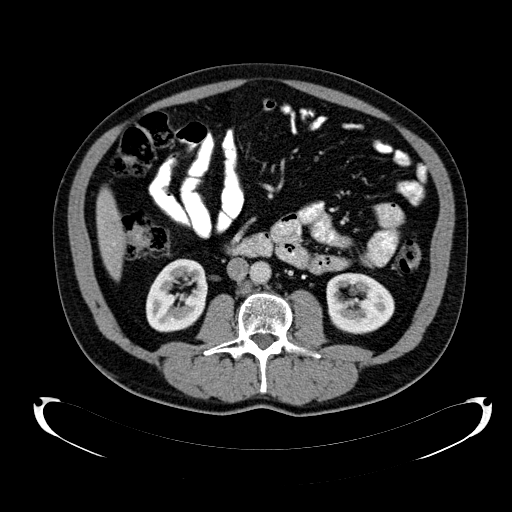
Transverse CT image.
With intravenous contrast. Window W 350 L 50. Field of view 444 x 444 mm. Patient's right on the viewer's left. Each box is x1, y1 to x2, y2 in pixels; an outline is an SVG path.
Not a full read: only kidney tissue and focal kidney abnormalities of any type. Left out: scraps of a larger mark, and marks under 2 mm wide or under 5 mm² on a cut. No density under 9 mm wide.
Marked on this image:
Right kidney tissue: outline M179 259L194 260L198 262L203 268L207 283L205 307L200 317L189 327L181 330H176L173 332L159 331L153 328L147 319V296L150 287L162 270L167 265Z. Left kidney tissue: outline M343 273L363 274L371 277L382 284L388 290L394 300L395 311L389 321L382 327L367 334H354L341 330L331 321L329 316L326 287L333 277Z.
No focal abnormality is marked in either kidney on this image.